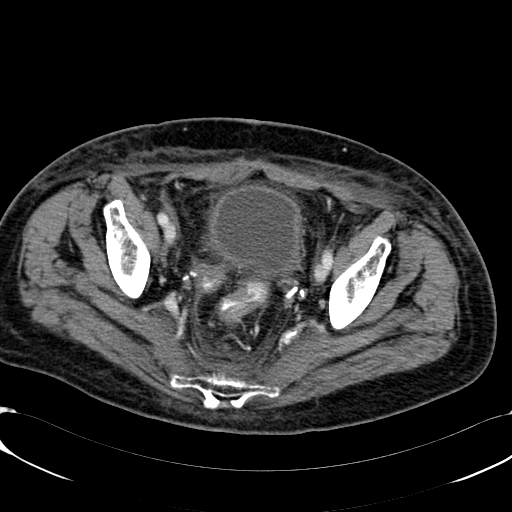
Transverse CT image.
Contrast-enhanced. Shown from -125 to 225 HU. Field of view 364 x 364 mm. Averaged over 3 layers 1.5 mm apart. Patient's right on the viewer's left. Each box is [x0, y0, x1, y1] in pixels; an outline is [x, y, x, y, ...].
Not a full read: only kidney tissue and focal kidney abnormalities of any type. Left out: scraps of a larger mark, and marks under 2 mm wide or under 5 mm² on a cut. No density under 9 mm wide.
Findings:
No kidney is on this slice, which lies roughly 11 cm below the level of the kidneys.